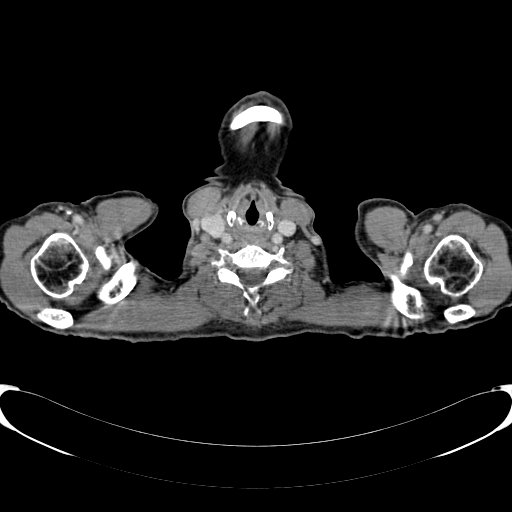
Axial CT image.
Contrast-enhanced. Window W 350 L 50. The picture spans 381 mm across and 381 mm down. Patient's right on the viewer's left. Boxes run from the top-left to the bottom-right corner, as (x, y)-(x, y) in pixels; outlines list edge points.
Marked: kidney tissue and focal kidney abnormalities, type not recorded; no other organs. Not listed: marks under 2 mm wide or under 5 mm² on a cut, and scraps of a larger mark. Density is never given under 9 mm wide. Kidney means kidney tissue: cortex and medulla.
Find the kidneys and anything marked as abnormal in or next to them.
No kidney is on this slice, which lies about 26 cm above the level of the kidneys.